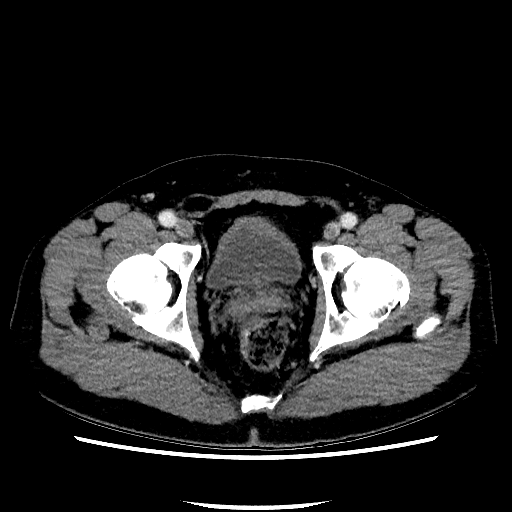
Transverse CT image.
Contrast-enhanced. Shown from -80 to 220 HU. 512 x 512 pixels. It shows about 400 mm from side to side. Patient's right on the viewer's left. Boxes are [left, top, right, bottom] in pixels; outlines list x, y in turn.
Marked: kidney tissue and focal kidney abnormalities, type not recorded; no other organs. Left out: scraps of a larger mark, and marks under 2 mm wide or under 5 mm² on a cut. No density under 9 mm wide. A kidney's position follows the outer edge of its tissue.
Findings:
No kidney is on this slice, which lies roughly 19 cm below the level of the kidneys.